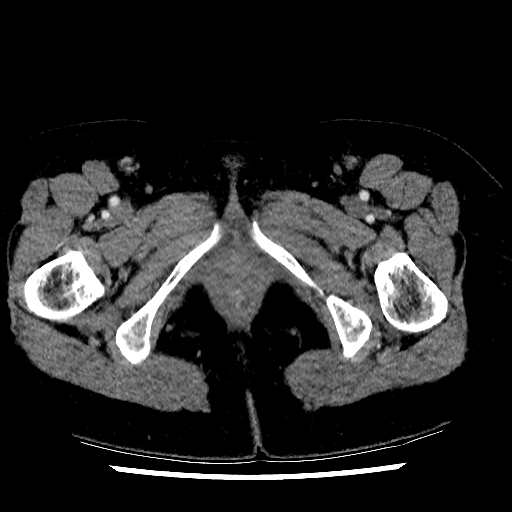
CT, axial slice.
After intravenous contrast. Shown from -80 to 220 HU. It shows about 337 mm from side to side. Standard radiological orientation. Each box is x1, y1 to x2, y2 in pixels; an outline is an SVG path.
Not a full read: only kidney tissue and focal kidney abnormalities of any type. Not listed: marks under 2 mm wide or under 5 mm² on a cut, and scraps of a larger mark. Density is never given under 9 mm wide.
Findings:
No kidney is on this slice, which lies about 22 cm below the level of the kidneys.